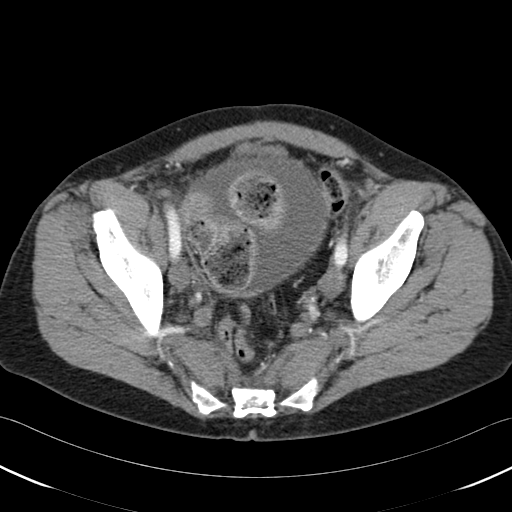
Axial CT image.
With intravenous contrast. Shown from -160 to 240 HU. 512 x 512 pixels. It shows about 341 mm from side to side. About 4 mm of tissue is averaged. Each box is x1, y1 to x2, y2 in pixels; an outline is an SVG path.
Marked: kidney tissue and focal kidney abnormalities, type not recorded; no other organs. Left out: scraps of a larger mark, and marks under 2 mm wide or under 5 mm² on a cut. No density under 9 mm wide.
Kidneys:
This slice is about 14 cm below the level of the kidneys and shows no kidney.